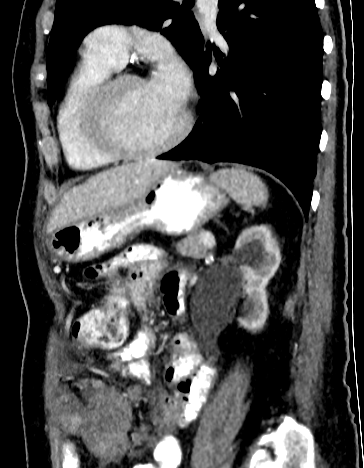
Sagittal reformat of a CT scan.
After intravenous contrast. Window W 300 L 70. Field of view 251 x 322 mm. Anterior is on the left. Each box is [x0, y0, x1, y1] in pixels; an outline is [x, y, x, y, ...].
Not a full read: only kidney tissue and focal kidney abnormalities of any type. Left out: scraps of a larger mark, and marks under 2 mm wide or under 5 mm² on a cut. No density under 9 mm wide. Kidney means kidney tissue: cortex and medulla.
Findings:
Left kidney tissue: outline [259, 225, 266, 225, 268, 227, 271, 237, 279, 250, 281, 260, 279, 266, 267, 283, 265, 290, 265, 297, 267, 300, 266, 307, 268, 314, 264, 320, 264, 324, 261, 327, 253, 329, 243, 325, 239, 321, 239, 318, 247, 316, 252, 310, 252, 306, 245, 295, 244, 273, 242, 267, 253, 267, 257, 265, 260, 262, 265, 251, 258, 244, 251, 244, 246, 247, 239, 248, 236, 248, 236, 243, 238, 237, 245, 229].
No lesion is recorded in the left kidney on this cut.